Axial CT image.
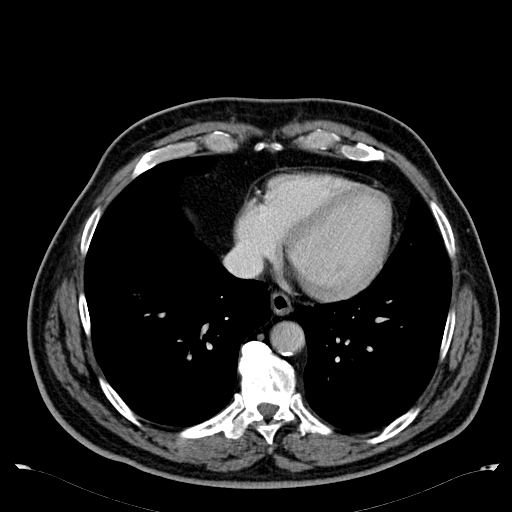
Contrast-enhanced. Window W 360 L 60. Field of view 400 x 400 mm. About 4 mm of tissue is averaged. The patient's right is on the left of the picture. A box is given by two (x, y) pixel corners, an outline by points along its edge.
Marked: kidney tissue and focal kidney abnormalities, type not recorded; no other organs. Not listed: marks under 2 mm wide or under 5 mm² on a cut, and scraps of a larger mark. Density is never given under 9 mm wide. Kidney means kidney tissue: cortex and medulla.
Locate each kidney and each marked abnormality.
The slice lies above the level of the kidneys, by roughly 7 cm; no kidney tissue is cut.